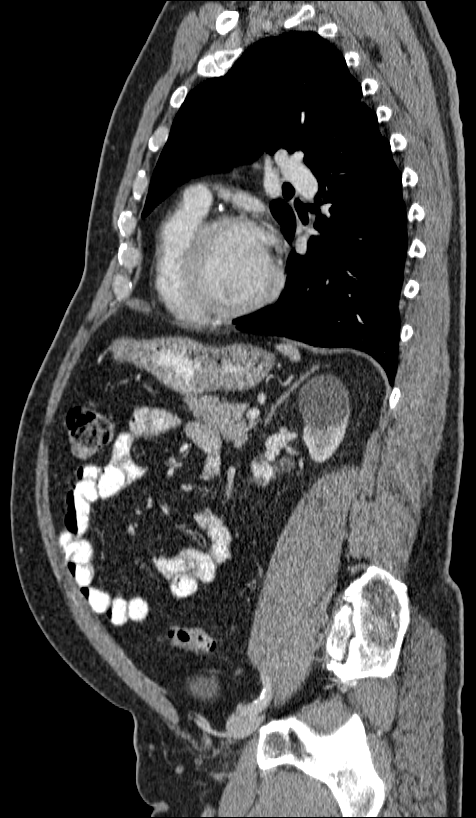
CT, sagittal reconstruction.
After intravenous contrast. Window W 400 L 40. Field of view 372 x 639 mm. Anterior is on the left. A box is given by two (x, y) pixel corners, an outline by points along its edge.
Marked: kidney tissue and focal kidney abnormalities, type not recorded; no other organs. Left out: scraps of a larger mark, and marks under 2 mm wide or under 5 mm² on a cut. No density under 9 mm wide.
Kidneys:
Left kidney tissue: in two parts, outline (252, 459) (256, 460) (257, 464) (263, 464) (264, 461) (268, 461) (268, 463) (270, 466) (268, 467) (273, 469) (272, 473) (273, 476) (270, 479) (271, 480) (267, 486) (264, 485) (266, 482) (266, 478) (265, 477) (261, 476) (258, 478) (254, 478) (252, 468) and outline (304, 420) (315, 426) (320, 426) (322, 428) (329, 428) (340, 422) (347, 422) (347, 428) (343, 440) (334, 453) (322, 463) (315, 463) (313, 461) (303, 439).
[{"finding": "abnormality", "kidney": "left", "notes": "only its edge is cut here", "location": "(254, 452)-(268, 466)"},
{"finding": "abnormality", "kidney": "left", "site": "lower third", "size": "9 mm", "location": "(254, 475)-(267, 487)"},
{"finding": "abnormality", "kidney": "left", "site": "upper third", "size": "45 mm", "density": "mean about 5 HU, hypodense to the adjacent parenchyma (75 HU)", "location": "outline (317, 374) (333, 374) (343, 382) (346, 389) (349, 392) (349, 413) (347, 416) (348, 422) (342, 422) (331, 428) (320, 428) (318, 426) (313, 426) (304, 420) (303, 414) (298, 405) (298, 398) (306, 382)"}]